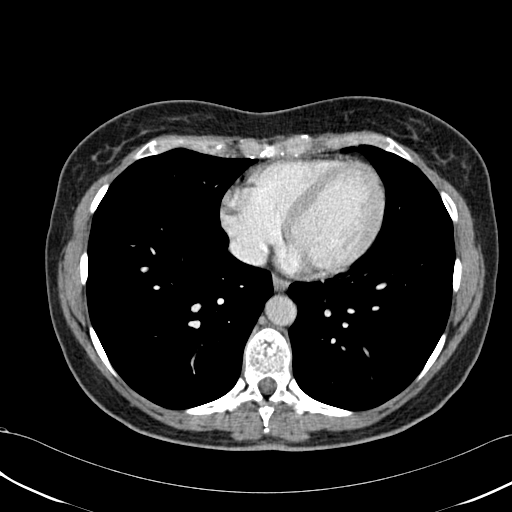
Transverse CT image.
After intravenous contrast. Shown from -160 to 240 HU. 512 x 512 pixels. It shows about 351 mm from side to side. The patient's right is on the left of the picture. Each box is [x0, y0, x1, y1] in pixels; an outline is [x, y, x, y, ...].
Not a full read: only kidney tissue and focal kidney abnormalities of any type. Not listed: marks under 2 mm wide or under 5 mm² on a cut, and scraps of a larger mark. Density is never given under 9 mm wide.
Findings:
The slice lies above the level of the kidneys, by roughly 6 cm; no kidney tissue is cut.